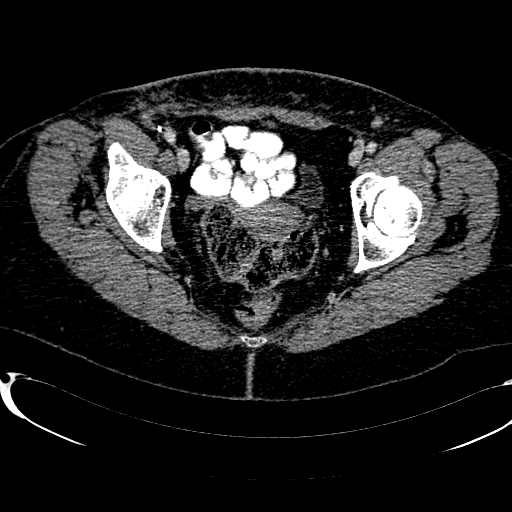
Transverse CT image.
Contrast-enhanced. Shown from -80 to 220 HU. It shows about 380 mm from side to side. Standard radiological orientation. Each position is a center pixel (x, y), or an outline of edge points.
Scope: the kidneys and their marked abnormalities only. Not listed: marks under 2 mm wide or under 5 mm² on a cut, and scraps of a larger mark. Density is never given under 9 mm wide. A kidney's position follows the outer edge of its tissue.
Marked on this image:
This slice is about 12 cm below the level of the kidneys and shows no kidney.